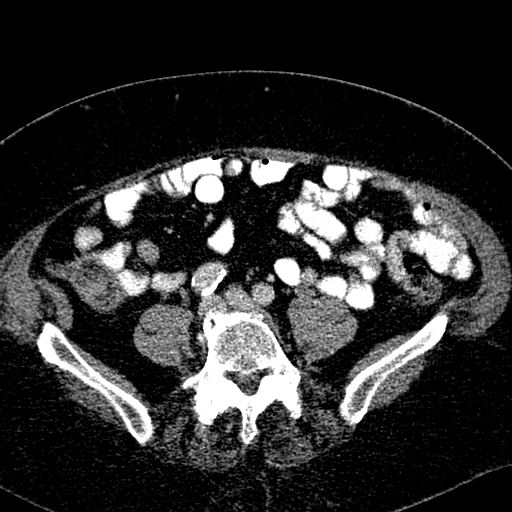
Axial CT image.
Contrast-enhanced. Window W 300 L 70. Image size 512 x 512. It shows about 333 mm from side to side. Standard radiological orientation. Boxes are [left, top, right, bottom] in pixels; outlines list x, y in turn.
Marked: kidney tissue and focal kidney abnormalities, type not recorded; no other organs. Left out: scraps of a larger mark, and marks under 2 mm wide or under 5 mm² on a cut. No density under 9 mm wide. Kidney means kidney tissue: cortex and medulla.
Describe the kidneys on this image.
This slice is about 3 cm below the level of the kidneys and shows no kidney.